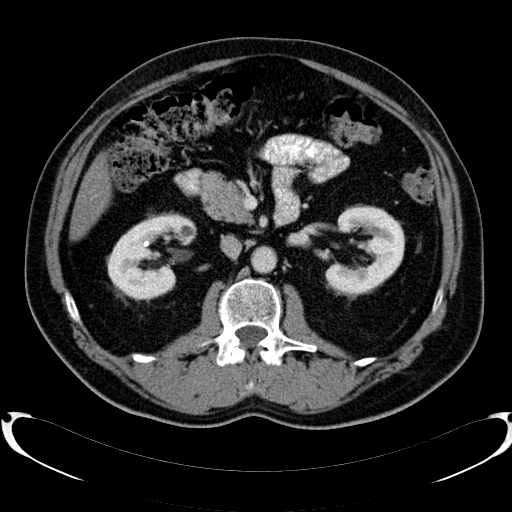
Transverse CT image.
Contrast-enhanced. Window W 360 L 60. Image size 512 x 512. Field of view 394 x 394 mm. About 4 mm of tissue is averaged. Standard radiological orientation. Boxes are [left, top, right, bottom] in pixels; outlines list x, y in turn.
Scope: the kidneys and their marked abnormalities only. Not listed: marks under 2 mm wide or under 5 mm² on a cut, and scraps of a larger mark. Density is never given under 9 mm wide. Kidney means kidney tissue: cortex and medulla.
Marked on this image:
Right kidney tissue: outline [162, 214, 174, 214, 188, 218, 194, 223, 196, 228, 192, 226, 185, 225, 180, 229, 181, 234, 187, 238, 195, 233, 196, 236, 189, 245, 183, 245, 178, 234, 178, 236, 174, 232, 170, 232, 159, 237, 148, 246, 152, 254, 147, 259, 144, 259, 138, 264, 139, 268, 144, 270, 155, 270, 164, 265, 168, 265, 176, 276, 176, 284, 171, 290, 153, 298, 147, 300, 134, 299, 117, 287, 109, 277, 108, 260, 116, 243, 122, 236, 137, 224, 141, 222, 146, 222], cut through its mid portion. Left kidney [325, 206, 407, 296]; the slice crosses its mid portion.
The right kidney has a lesion of 11 x 10 mm, anteromedial part, at [179, 224, 196, 239]; attenuation near 20 HU, hypodense to the adjacent parenchyma (130 HU).
No lesion is recorded in the left kidney on this cut.